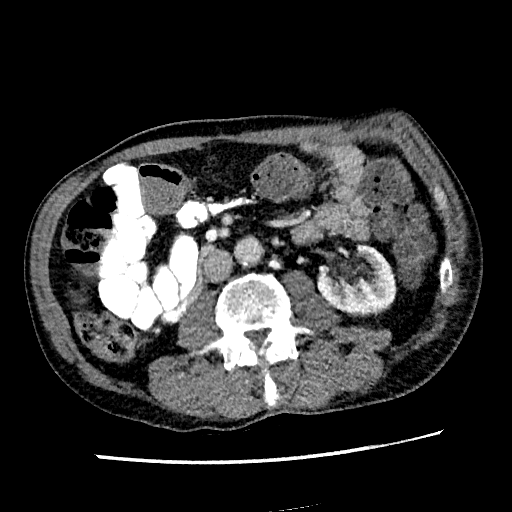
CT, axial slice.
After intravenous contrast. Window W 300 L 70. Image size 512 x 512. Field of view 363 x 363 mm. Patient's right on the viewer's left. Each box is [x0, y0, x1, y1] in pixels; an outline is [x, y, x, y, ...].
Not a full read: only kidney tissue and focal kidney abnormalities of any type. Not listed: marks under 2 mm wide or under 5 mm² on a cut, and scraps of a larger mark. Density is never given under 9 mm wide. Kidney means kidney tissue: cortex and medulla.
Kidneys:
The right kidney is not seen on this cut. The left renal parenchyma is at [315, 243, 398, 318], at the level of its mid portion.
No focal abnormality is marked in the left kidney on this image.